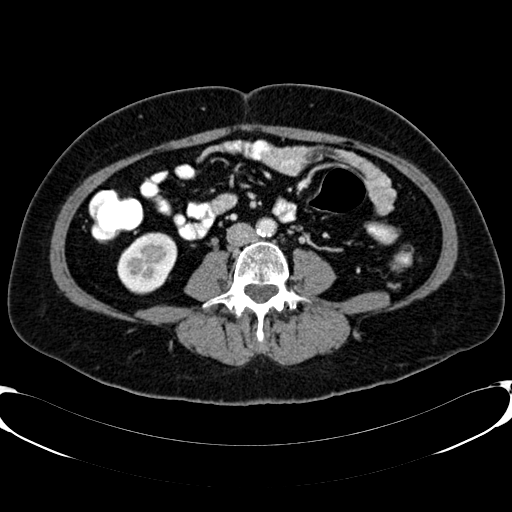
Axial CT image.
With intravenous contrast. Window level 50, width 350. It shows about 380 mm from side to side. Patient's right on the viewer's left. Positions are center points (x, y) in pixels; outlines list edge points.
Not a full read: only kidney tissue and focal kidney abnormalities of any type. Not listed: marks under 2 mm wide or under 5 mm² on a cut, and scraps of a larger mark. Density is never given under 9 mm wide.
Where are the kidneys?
Right kidney tissue: outline (153, 232) (163, 232) (169, 235) (174, 240) (177, 249) (177, 258) (174, 266) (169, 273) (167, 281) (161, 287) (149, 293) (136, 293) (127, 288) (120, 281) (117, 271) (117, 263) (124, 250) (132, 242) (141, 236), at the level of its lower third. The left kidney is not seen on this cut.
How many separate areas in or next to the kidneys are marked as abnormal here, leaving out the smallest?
None.
No focal abnormality is recorded in the right kidney on this cut.